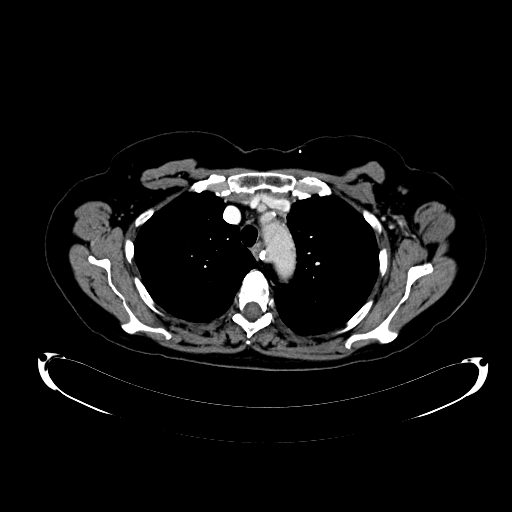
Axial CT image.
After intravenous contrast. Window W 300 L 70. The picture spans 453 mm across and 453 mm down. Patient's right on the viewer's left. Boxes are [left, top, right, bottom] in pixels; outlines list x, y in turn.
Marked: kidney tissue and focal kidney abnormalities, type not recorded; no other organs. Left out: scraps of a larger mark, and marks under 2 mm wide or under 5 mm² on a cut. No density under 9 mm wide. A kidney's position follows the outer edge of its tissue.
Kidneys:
No kidney is on this slice, which lies roughly 21 cm above the level of the kidneys.